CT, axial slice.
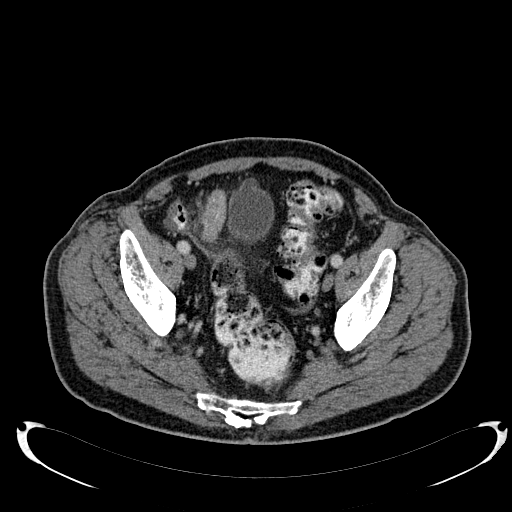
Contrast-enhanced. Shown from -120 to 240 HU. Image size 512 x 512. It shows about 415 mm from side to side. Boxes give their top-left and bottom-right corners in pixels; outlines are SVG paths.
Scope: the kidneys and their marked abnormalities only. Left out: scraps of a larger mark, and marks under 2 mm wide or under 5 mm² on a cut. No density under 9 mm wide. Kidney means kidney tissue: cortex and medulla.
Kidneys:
The slice lies below the level of the kidneys, by about 11 cm; no kidney tissue is cut.